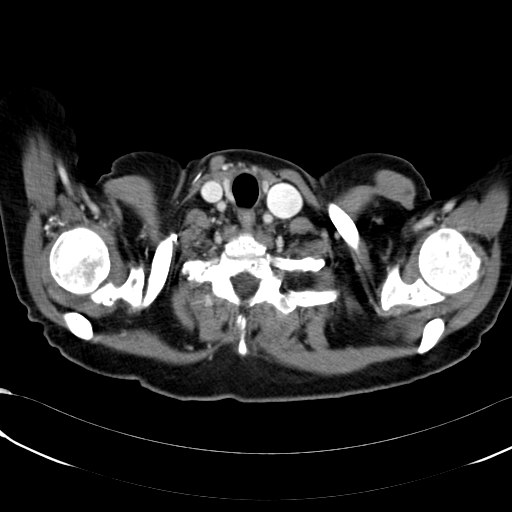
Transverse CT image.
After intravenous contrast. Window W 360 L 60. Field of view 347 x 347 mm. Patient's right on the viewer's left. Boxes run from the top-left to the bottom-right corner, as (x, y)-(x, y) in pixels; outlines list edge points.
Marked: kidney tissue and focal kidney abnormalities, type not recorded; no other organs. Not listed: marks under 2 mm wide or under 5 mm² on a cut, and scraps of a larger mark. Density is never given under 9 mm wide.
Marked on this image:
The slice lies above the level of the kidneys, by roughly 23 cm; no kidney tissue is cut.